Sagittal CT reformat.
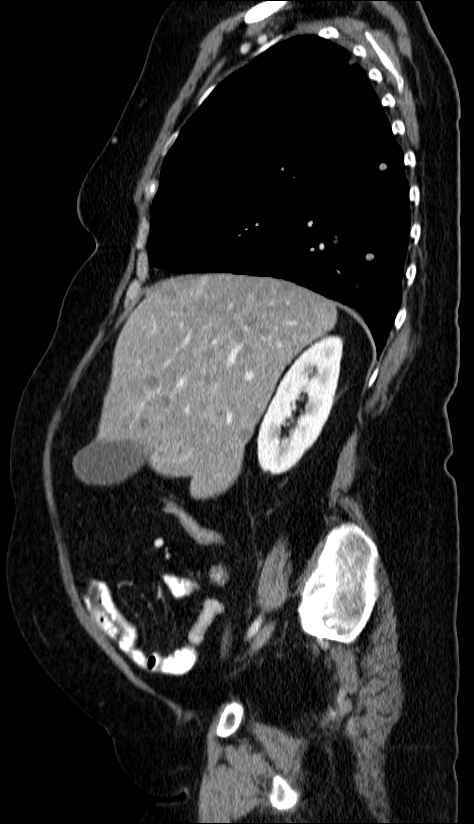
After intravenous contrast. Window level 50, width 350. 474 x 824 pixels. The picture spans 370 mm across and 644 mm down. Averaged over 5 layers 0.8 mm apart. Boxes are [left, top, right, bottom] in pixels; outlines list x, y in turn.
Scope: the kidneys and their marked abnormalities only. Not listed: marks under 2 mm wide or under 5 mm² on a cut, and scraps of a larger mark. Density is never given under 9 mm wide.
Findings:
The right renal parenchyma is at [256, 335, 345, 476].
No focal abnormality is marked in the right kidney on this image.